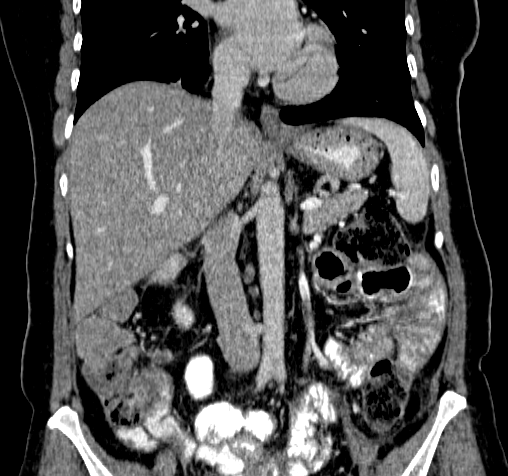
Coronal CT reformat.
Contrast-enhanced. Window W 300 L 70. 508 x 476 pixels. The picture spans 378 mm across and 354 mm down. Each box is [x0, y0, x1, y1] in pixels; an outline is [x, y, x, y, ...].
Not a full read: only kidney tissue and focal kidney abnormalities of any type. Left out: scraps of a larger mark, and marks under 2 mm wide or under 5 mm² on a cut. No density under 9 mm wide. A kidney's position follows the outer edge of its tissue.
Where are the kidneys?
Right kidney tissue: outline [176, 306, 186, 306, 192, 310, 193, 322, 188, 328, 184, 328, 180, 323, 175, 320, 174, 309]. No left kidney on this image.
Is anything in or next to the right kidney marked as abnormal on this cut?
No. The right kidney shows no marked focal lesion here.
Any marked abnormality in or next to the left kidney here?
No.